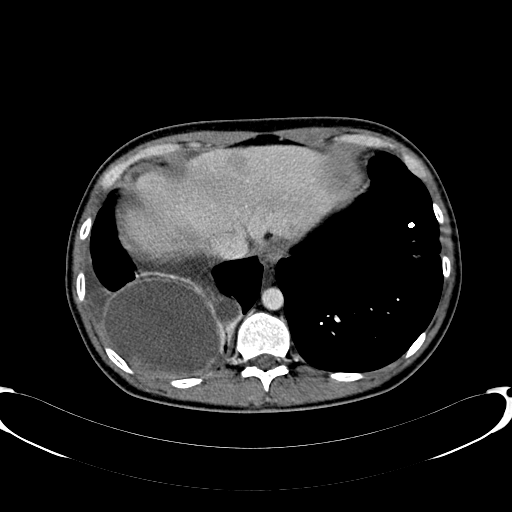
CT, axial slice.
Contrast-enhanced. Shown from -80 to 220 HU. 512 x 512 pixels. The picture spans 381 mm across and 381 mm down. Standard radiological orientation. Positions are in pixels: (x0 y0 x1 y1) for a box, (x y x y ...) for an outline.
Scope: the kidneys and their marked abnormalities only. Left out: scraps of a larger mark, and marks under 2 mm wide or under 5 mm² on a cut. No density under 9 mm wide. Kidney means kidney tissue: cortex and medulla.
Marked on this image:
No kidney is on this slice, which lies about 3 cm above the level of the kidneys.